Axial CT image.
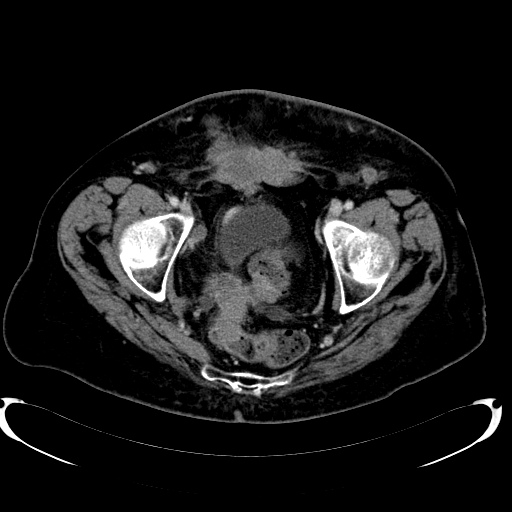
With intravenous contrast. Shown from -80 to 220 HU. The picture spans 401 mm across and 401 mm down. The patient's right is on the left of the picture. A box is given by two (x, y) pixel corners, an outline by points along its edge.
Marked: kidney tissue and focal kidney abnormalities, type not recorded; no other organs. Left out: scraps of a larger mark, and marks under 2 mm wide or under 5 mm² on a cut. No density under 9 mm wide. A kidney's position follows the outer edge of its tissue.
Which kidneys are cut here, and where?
This slice is about 12 cm below the level of the kidneys and shows no kidney.
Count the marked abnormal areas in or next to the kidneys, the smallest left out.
None.